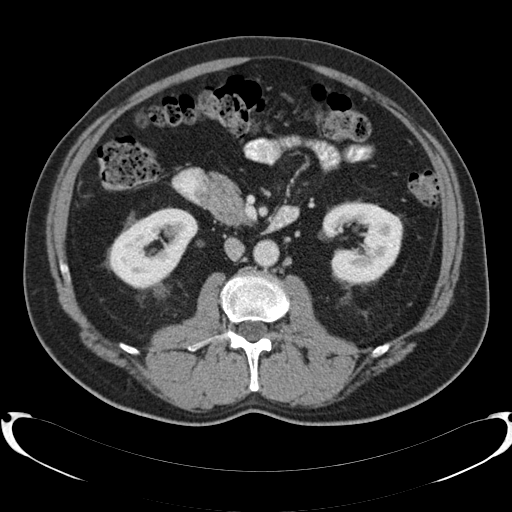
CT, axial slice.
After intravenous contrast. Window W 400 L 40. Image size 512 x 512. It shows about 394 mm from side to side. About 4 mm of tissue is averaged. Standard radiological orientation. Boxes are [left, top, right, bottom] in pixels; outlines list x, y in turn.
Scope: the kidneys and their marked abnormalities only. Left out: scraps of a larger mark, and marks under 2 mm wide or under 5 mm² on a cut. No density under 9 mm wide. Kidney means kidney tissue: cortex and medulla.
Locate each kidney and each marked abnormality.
Right kidney [109, 206, 199, 289]. The left renal parenchyma is at [322, 202, 404, 285].
No focal lesion is recorded in the left kidney on this cut.